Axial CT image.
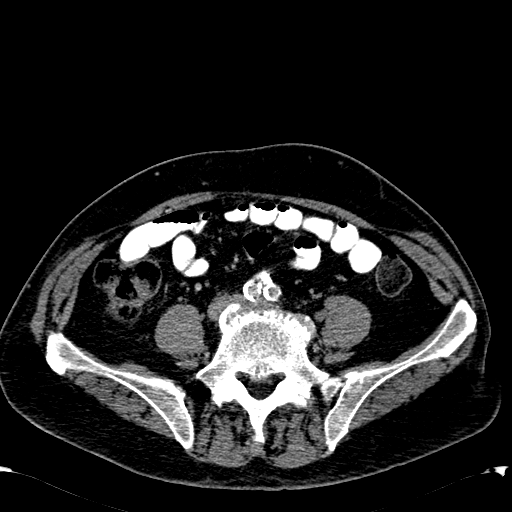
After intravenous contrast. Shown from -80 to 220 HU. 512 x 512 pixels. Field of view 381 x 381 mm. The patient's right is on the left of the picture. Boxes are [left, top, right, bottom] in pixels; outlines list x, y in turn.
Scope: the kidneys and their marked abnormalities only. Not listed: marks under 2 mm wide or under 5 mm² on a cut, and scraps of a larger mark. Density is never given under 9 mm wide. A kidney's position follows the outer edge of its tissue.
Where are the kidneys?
No kidney is on this slice, which lies about 5 cm below the level of the kidneys.
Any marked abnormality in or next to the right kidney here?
No.
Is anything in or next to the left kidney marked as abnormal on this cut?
No.